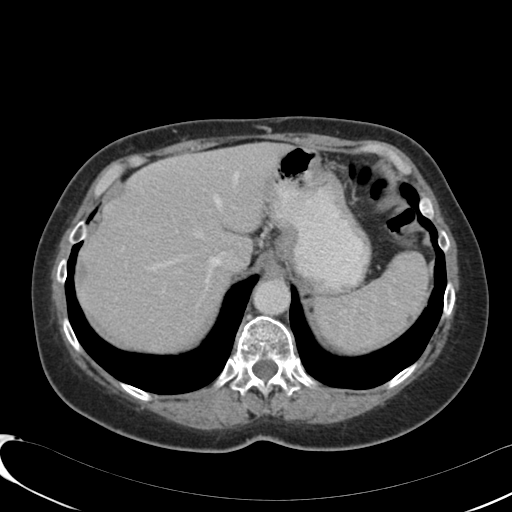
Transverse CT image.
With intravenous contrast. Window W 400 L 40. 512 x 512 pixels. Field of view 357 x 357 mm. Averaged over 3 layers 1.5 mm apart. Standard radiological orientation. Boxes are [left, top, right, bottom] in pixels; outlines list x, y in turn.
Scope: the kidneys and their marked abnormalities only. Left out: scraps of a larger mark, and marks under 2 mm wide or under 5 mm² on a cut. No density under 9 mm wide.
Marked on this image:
This slice is less than 3 cm above the level of the kidneys and shows no kidney.